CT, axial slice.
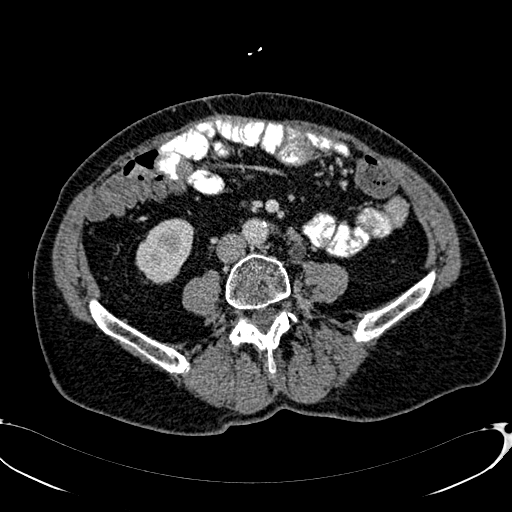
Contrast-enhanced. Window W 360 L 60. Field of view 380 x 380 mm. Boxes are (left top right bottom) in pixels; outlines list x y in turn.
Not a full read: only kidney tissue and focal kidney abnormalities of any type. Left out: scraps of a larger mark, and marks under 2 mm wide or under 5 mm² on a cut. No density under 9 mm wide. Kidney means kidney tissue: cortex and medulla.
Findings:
The right renal parenchyma is at (135 218 195 283). The left kidney is not seen on this cut.
No focal abnormality is marked in the right kidney on this image.